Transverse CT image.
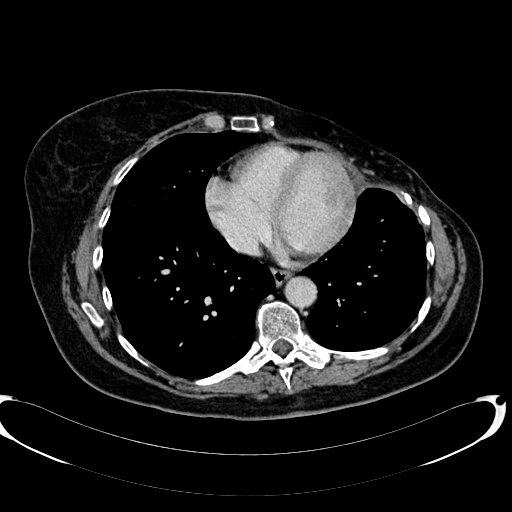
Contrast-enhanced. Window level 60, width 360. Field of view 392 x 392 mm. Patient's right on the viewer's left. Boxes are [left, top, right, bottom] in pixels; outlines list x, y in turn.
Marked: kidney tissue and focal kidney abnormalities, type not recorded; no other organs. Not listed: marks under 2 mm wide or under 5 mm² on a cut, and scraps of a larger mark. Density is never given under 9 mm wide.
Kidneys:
No kidney is on this slice, which lies roughly 8 cm above the level of the kidneys.